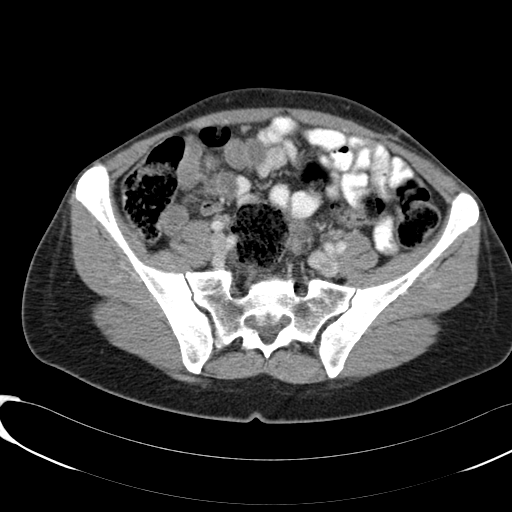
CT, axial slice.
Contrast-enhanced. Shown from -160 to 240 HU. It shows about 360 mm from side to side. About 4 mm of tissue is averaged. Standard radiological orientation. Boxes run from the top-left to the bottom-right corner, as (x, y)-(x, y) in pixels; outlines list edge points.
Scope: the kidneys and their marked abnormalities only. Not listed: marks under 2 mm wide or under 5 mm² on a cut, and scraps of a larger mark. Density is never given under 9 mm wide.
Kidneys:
No kidney is on this slice, which lies roughly 7 cm below the level of the kidneys.